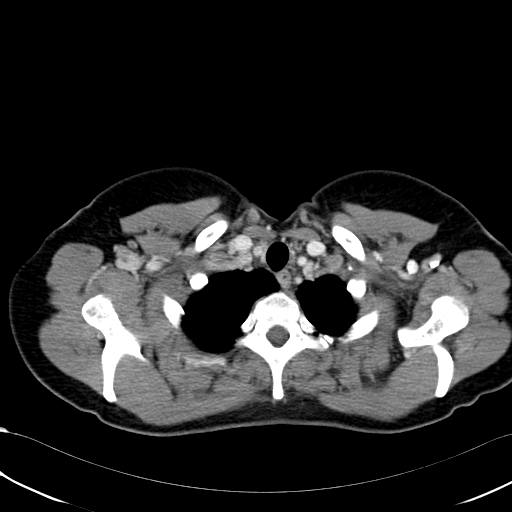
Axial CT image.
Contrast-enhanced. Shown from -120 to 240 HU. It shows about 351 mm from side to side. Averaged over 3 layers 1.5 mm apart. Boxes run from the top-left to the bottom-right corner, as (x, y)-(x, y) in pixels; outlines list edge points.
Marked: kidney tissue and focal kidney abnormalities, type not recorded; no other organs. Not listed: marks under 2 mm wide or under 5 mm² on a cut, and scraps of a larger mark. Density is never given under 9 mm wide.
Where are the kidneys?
No kidney is on this slice, which lies roughly 22 cm above the level of the kidneys.
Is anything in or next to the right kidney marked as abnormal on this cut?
No.
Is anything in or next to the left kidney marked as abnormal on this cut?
No.